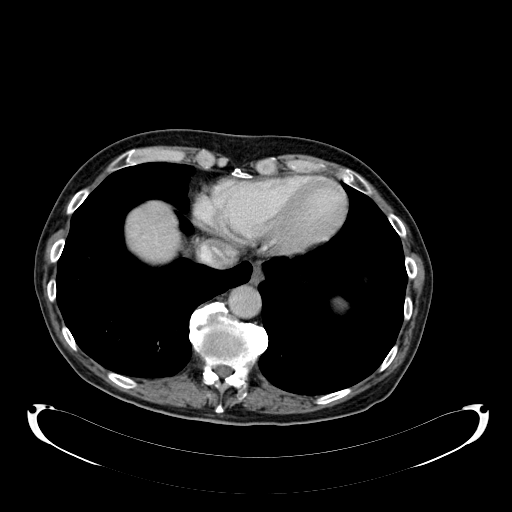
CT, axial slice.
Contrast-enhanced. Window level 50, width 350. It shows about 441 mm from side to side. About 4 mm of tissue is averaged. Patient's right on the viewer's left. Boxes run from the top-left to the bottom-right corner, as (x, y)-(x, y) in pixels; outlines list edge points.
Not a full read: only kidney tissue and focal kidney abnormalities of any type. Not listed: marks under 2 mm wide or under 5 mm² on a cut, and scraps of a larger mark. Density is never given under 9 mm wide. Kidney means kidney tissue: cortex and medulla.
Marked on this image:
No kidney is on this slice, which lies roughly 3 cm above the level of the kidneys.